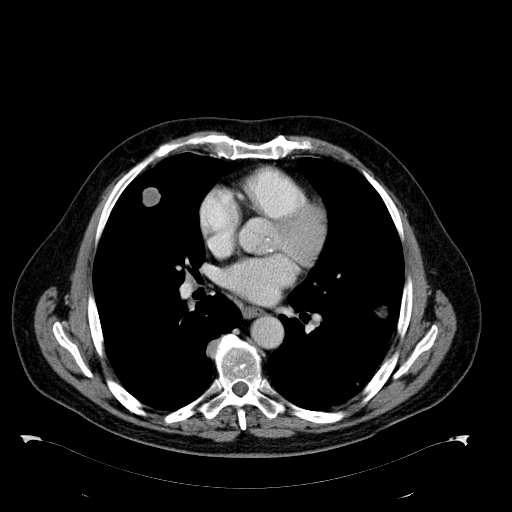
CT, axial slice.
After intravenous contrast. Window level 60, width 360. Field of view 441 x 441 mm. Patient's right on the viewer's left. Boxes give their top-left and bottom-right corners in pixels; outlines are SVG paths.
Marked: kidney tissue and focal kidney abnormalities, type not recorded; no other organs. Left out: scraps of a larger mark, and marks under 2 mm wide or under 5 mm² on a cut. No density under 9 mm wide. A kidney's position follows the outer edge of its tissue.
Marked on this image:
This slice is roughly 10 cm above the level of the kidneys and shows no kidney.